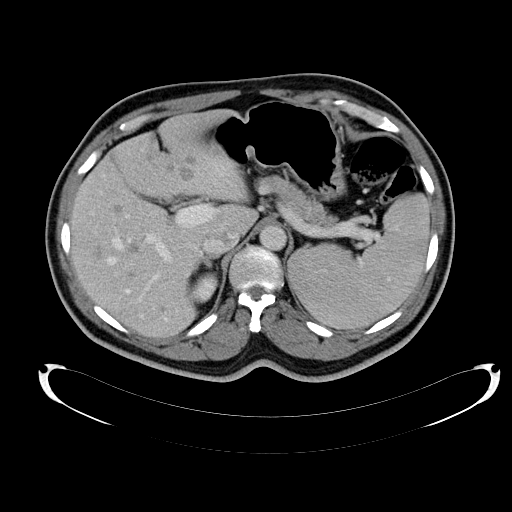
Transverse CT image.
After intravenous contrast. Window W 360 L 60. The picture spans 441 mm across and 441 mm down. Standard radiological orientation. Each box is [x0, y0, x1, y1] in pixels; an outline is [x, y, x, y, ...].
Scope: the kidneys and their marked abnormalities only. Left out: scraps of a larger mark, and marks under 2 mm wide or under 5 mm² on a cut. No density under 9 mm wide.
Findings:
Right kidney tissue: outline [203, 276, 214, 277, 216, 281, 216, 288, 209, 300, 199, 301, 196, 300, 193, 296, 192, 290, 197, 281], cut through its upper pole. No left kidney on this image.